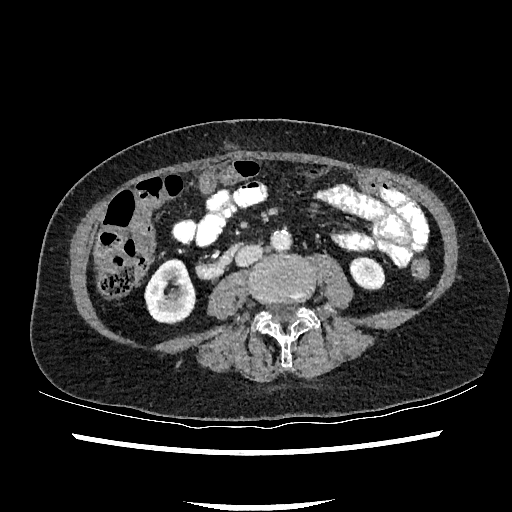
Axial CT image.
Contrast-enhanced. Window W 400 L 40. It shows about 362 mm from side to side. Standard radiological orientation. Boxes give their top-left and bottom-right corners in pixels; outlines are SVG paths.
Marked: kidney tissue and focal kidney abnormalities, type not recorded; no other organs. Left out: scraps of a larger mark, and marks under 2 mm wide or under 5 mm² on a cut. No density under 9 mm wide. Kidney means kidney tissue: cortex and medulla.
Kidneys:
Right kidney x1=144 y1=259 x2=196 y2=324, cut through its lower pole. The left renal parenchyma is at x1=349 y1=257 x2=386 y2=291, at the level of its lower pole.
No focal abnormality is marked in either kidney on this image.